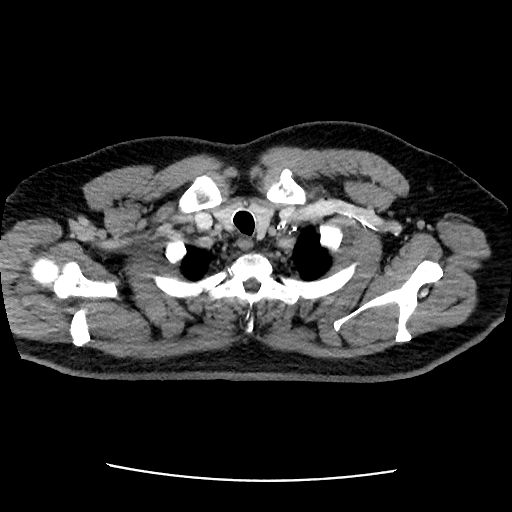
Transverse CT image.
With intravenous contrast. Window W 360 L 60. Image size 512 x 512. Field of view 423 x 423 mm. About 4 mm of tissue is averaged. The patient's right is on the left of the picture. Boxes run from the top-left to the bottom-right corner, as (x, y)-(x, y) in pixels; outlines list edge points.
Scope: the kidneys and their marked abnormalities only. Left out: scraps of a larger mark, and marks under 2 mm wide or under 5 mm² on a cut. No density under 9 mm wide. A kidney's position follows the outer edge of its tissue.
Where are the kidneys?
This slice is roughly 26 cm above the level of the kidneys and shows no kidney.
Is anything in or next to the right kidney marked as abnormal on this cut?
No.
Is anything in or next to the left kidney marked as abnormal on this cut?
No.